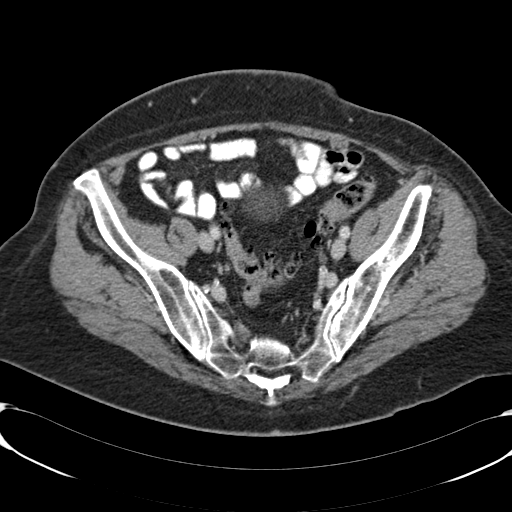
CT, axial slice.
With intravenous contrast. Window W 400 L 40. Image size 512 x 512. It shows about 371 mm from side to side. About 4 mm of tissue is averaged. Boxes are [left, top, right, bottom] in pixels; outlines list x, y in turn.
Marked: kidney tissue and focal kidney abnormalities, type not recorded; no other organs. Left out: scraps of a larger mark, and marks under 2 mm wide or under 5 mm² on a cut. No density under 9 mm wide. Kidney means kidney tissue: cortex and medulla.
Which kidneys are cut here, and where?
The slice lies below the level of the kidneys, by roughly 10 cm; no kidney tissue is cut.
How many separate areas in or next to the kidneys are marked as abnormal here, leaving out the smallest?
None.